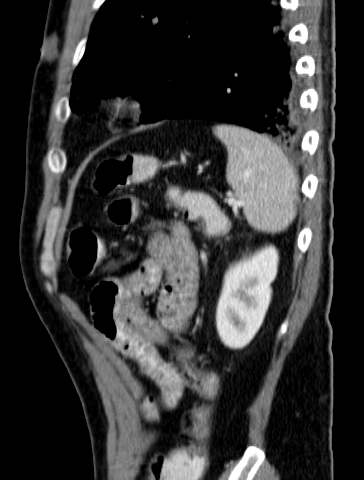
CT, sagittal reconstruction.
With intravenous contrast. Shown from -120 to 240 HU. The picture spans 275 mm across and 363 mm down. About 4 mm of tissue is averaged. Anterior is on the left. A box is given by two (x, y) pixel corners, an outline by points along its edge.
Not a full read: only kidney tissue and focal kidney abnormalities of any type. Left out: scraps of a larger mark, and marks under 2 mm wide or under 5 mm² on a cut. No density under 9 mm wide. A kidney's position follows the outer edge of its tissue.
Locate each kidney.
Left kidney tissue: outline (266, 246) (273, 246) (278, 251) (279, 254) (278, 271) (271, 287) (272, 296) (270, 305) (268, 307) (262, 326) (250, 343) (242, 349) (230, 349) (222, 343) (216, 325) (217, 303) (221, 294) (223, 277) (226, 270) (232, 264) (235, 264) (240, 260) (244, 260) (248, 256).
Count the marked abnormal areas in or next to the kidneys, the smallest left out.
None.
No focal lesion is recorded in the left kidney on this cut.